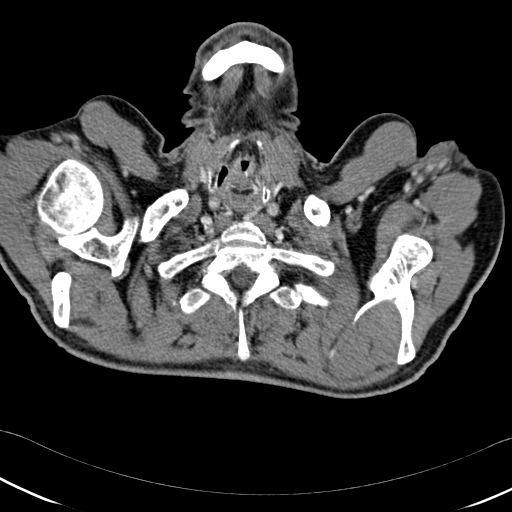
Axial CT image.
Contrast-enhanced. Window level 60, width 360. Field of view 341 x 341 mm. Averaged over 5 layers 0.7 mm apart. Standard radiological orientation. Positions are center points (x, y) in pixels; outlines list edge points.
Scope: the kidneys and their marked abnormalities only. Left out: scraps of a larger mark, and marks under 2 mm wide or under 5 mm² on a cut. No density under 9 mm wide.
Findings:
The slice lies above the level of the kidneys, by roughly 26 cm; no kidney tissue is cut.